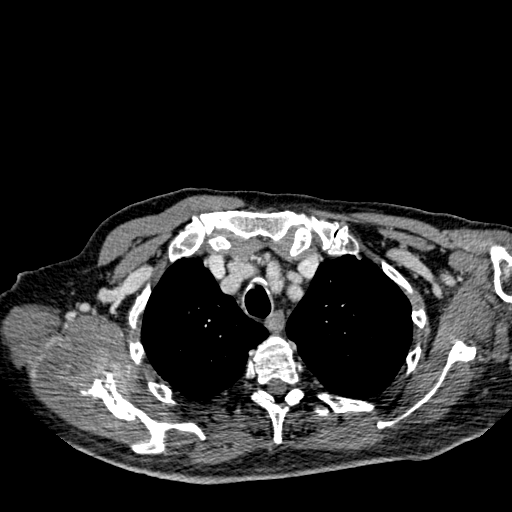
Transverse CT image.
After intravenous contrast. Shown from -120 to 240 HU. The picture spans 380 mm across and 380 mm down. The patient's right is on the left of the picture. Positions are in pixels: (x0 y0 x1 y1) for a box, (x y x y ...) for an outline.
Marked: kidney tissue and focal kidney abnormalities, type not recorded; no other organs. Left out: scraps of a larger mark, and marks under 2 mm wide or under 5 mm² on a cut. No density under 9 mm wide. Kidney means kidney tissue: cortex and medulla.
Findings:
This slice is roughly 23 cm above the level of the kidney and shows no kidney.